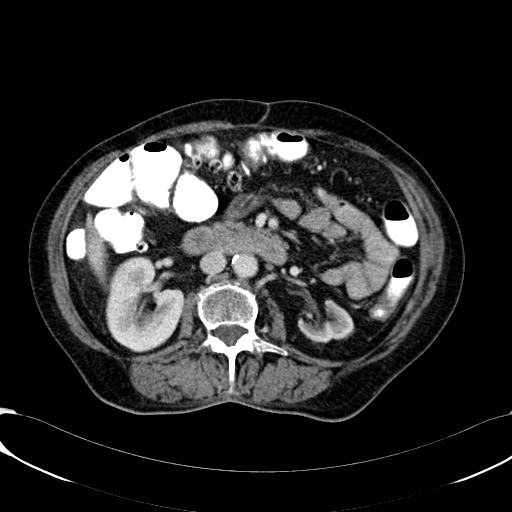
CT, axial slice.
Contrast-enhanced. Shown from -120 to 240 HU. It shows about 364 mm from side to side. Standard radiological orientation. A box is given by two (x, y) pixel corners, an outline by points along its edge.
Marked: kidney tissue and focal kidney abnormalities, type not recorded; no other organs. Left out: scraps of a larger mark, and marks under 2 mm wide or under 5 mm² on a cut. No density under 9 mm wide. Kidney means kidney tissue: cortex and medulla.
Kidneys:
Right kidney tissue: (105, 257)-(186, 353). Left kidney (297, 298)-(355, 344); the slice crosses its mid portion.
No focal abnormality is marked in either kidney on this image.